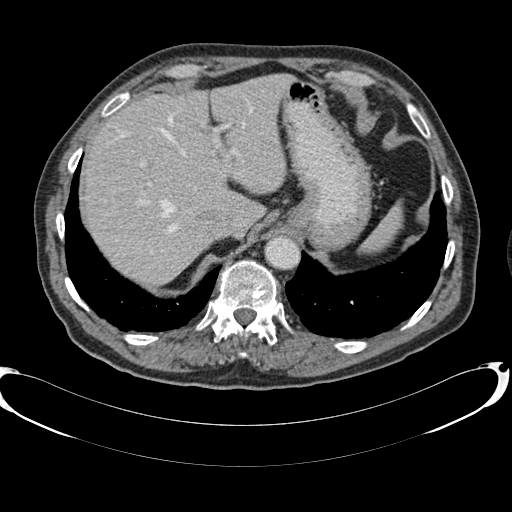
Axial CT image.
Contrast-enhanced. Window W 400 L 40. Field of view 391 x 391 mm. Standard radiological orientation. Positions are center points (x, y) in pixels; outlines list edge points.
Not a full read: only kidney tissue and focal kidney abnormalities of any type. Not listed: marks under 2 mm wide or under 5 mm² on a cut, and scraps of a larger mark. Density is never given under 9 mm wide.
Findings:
No kidney is on this slice, which lies roughly 3 cm above the level of the kidneys.